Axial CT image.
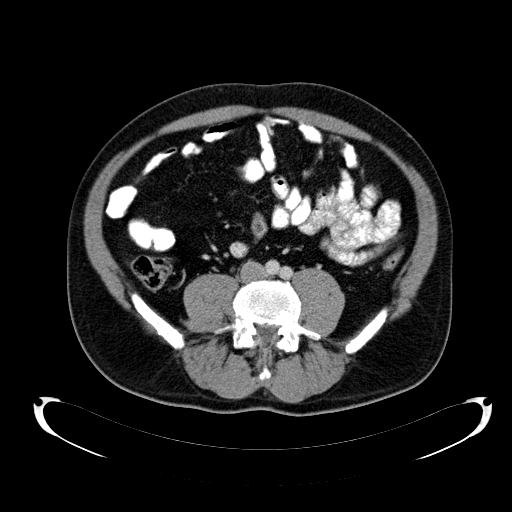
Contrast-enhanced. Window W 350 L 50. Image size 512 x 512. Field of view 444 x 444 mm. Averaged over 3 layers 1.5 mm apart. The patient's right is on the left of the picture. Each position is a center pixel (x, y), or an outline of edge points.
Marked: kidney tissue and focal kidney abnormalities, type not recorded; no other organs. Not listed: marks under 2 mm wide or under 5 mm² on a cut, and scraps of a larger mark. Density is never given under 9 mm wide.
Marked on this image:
No kidney is on this slice, which lies less than 3 cm below the level of the kidneys.